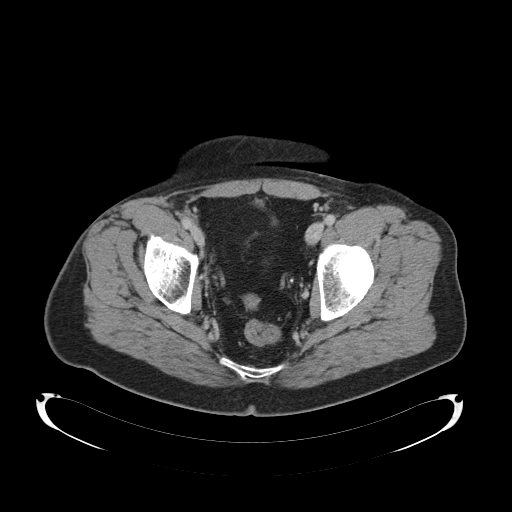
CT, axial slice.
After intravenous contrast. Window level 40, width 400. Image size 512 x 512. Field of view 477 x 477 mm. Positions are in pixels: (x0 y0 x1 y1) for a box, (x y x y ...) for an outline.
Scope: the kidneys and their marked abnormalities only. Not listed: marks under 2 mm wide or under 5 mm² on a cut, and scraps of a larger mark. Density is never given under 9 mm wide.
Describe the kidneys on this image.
This slice is about 17 cm below the level of the kidneys and shows no kidney.